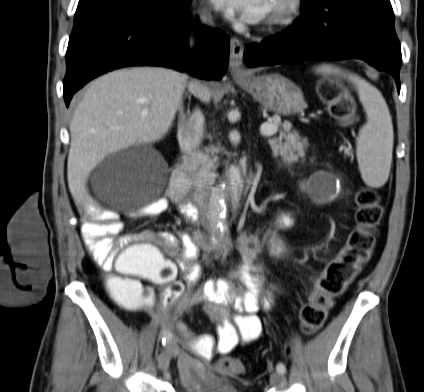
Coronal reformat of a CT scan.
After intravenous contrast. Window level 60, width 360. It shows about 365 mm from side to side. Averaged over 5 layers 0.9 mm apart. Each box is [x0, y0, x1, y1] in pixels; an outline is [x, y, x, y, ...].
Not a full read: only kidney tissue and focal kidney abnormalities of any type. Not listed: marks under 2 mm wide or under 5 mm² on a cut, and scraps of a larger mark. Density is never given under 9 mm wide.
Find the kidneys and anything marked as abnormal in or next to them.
No right kidney tissue is outlined on this cut, only the focal abnormality. The left renal parenchyma is at [297, 176, 311, 190].
69 x 58 mm focal abnormality of the right kidney, outline [138, 144, 149, 144, 165, 157, 169, 166, 167, 187, 152, 205, 147, 206, 142, 212, 128, 215, 119, 212, 113, 212, 93, 191, 91, 186, 92, 170, 101, 160, 105, 158, 105, 154, 114, 153, 125, 147]; attenuation near 15 HU, near water density. 30 x 27 mm focal abnormality of the left kidney, outline [319, 171, 328, 171, 335, 175, 337, 178, 337, 186, 338, 187, 337, 196, 332, 201, 323, 205, 317, 205, 313, 203, 307, 193, 310, 176, 313, 173]; mean about 20 HU, similar to the adjacent parenchyma (30 HU).
Impression: two marked focal abnormalities on this image, the largest 69 x 58 mm on the right.